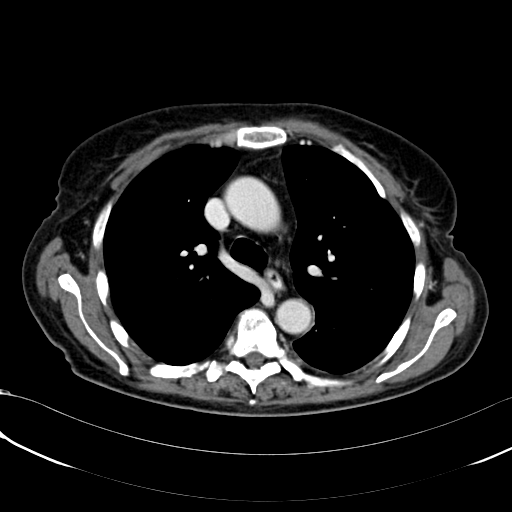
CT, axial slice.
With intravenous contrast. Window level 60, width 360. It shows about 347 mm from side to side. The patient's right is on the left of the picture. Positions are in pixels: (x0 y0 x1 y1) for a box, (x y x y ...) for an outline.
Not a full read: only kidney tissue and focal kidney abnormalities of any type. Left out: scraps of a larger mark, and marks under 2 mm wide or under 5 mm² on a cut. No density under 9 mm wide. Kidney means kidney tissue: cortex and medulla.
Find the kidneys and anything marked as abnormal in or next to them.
The slice lies above the level of the kidneys, by roughly 14 cm; no kidney tissue is cut.